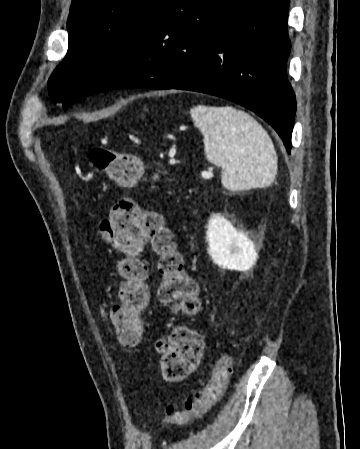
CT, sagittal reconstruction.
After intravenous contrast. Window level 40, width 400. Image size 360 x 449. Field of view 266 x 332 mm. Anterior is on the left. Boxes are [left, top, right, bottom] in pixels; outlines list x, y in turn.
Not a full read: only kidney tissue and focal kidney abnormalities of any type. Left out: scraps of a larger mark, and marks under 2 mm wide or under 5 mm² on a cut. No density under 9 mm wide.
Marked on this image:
The left renal parenchyma is at [205, 214, 259, 273].
The left kidney shows no marked abnormality here.